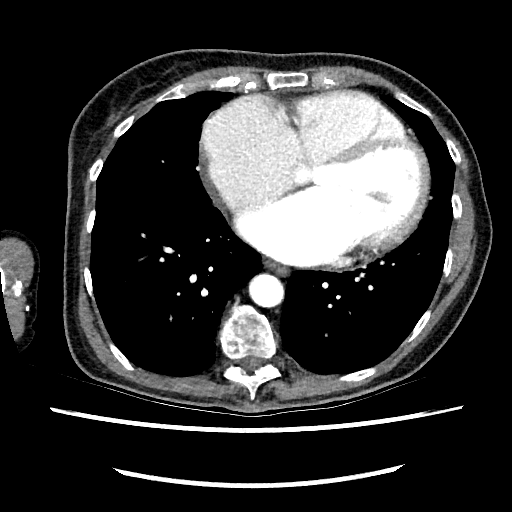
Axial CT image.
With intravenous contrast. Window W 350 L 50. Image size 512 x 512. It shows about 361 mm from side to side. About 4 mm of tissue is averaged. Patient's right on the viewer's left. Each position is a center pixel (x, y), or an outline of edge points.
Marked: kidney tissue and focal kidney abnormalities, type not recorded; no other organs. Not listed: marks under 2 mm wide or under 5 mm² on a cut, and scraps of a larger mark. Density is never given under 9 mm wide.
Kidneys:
No kidney is on this slice, which lies about 4 cm above the level of the kidneys.